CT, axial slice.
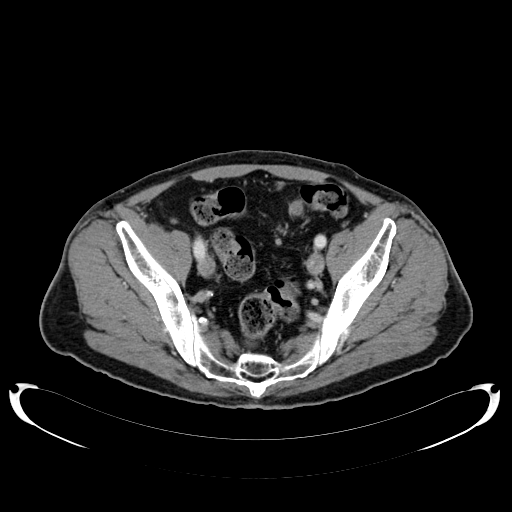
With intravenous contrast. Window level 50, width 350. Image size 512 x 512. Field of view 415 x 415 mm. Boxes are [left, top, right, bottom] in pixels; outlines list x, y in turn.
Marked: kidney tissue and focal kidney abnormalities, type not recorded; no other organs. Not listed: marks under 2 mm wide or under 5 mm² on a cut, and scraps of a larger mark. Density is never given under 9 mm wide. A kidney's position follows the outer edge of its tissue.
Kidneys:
This slice is roughly 12 cm below the level of the kidneys and shows no kidney.